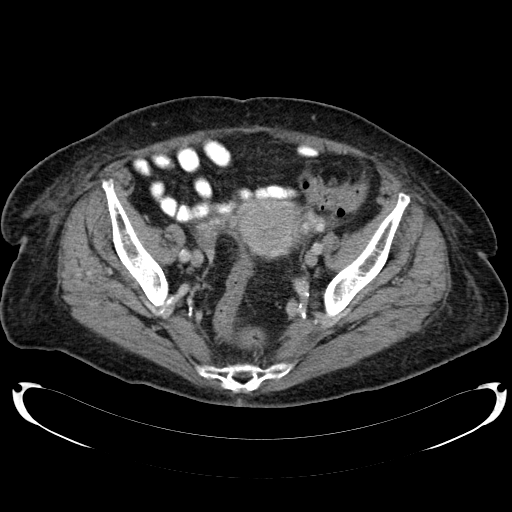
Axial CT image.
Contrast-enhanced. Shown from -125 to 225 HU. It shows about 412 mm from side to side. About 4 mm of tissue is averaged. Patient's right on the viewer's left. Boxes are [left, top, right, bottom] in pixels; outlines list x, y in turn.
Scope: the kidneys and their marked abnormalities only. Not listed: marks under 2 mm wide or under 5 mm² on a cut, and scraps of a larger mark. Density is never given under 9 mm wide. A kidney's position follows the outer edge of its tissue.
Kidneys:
This slice is roughly 10 cm below the level of the kidneys and shows no kidney.